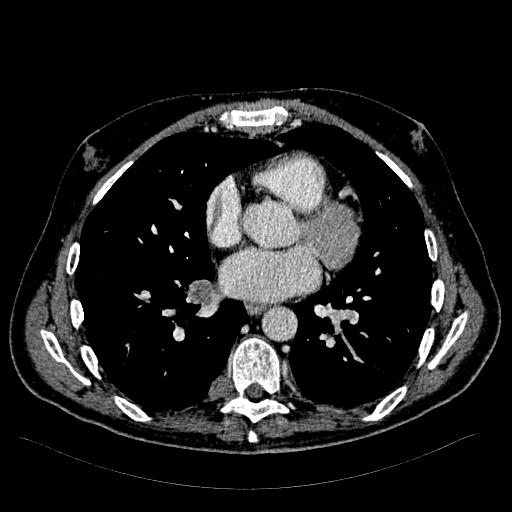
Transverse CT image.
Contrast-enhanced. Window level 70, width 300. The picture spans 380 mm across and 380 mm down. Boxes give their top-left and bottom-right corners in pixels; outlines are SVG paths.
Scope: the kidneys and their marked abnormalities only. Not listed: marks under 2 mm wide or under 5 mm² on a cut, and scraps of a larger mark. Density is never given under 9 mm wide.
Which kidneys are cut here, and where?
No kidney is on this slice, which lies about 12 cm above the level of the kidneys.
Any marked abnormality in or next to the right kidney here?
No.
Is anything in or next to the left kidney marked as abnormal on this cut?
No.